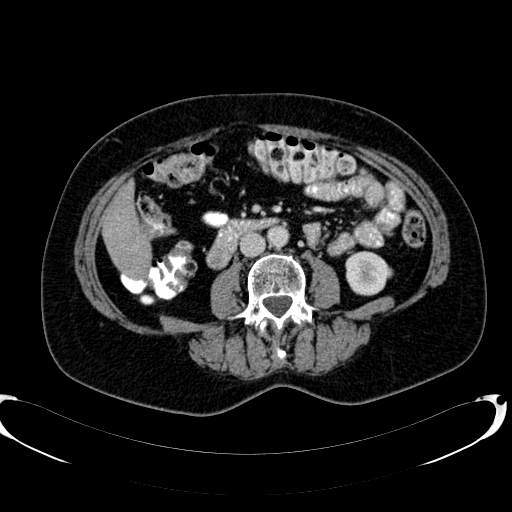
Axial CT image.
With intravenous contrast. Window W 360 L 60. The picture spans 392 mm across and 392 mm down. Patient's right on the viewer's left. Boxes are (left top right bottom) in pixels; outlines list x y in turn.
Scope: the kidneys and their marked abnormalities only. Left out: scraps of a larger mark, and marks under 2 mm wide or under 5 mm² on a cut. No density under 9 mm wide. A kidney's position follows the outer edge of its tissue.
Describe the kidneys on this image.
The right kidney ends at about this level. Left kidney tissue: outline (358 252 375 253 376 255 380 256 389 266 391 266 393 270 392 277 385 284 384 289 380 293 375 295 362 295 355 293 351 289 349 283 347 282 346 261 350 256), at the level of its lower pole.
No abnormality is recorded in the left kidney on this cut.